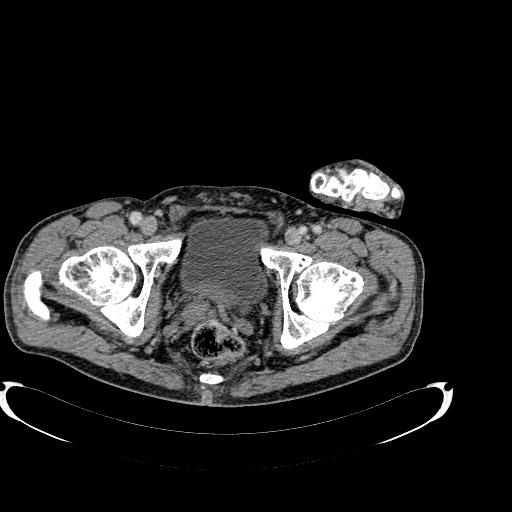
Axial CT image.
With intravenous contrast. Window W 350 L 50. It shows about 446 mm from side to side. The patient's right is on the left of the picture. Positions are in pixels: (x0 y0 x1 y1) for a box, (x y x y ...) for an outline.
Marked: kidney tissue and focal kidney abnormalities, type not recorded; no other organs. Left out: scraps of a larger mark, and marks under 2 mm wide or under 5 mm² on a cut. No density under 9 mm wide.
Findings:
No kidney is on this slice, which lies roughly 17 cm below the level of the kidneys.